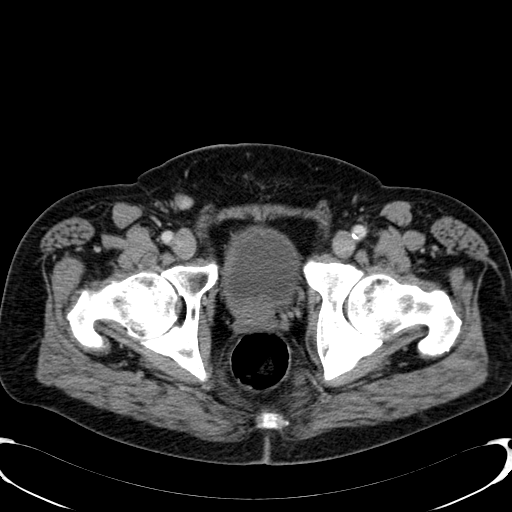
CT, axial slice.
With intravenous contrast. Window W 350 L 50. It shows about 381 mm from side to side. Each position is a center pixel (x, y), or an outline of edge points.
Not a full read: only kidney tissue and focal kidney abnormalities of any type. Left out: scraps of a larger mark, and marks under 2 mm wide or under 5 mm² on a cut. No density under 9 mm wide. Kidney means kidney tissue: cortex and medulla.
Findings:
The slice lies below the level of the kidneys, by roughly 18 cm; no kidney tissue is cut.